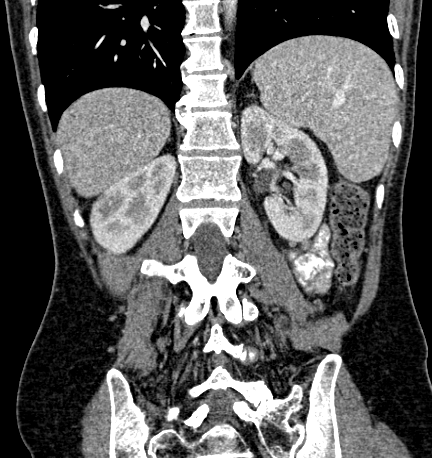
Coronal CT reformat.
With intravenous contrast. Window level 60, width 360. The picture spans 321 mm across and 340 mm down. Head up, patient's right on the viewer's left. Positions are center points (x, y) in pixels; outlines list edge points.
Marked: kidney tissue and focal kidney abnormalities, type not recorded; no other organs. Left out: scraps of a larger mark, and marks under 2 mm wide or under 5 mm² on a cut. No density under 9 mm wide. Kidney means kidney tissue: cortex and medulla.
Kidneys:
Right kidney tissue: outline (160, 155) (170, 155) (174, 159) (175, 173) (171, 178) (170, 189) (165, 197) (164, 202) (155, 220) (149, 229) (129, 249) (127, 249) (124, 252) (108, 252) (102, 246) (99, 245) (94, 236) (93, 222) (91, 220) (91, 212) (93, 210) (94, 203) (98, 200) (98, 198) (105, 190) (115, 183) (117, 180). Left kidney tissue: outline (250, 105) (256, 105) (263, 108) (271, 116) (282, 123) (295, 127) (306, 133) (318, 147) (323, 157) (327, 167) (327, 175) (329, 177) (329, 182) (327, 185) (326, 205) (324, 207) (322, 221) (315, 234) (310, 239) (302, 242) (289, 242) (285, 240) (273, 227) (268, 218) (264, 206) (264, 201) (268, 196) (278, 196) (291, 207) (299, 206) (295, 204) (292, 192) (292, 182) (296, 181) (299, 178) (299, 176) (298, 172) (292, 168) (293, 164) (289, 160) (289, 157) (274, 142) (273, 142) (265, 151) (263, 157) (257, 165) (248, 163) (244, 156) (243, 147) (241, 143) (241, 118) (244, 110).
No abnormality is recorded in either kidney on this cut.